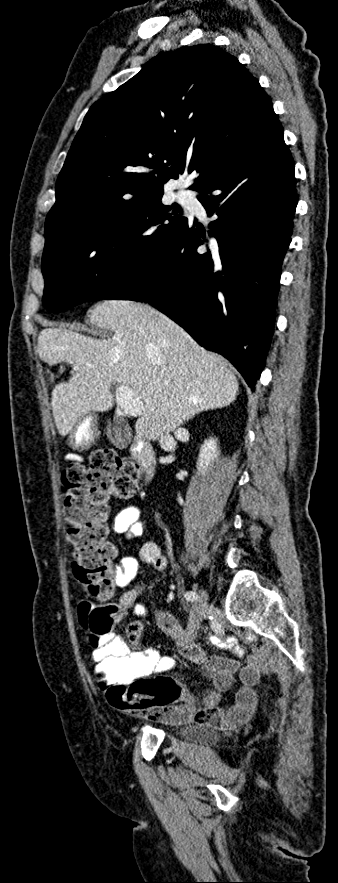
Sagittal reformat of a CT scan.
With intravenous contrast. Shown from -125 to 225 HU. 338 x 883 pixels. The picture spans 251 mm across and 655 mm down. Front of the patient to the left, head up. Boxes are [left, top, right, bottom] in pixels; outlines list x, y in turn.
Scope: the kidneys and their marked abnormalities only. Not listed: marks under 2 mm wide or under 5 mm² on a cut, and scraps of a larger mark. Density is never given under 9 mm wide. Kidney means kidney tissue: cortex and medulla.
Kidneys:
Right kidney tissue: [197, 438, 219, 471].
No focal abnormality is marked in the right kidney on this image.